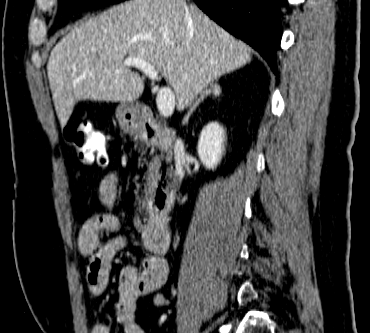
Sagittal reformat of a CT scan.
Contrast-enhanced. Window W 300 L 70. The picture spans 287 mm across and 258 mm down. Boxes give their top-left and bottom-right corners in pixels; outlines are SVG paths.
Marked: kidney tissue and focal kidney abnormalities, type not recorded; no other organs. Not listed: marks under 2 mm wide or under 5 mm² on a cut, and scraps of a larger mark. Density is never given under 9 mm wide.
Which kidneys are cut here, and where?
Right kidney tissue: x1=196 y1=123 x2=227 y2=171.
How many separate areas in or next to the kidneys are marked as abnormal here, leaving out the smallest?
None.
The right kidney shows no marked focal abnormality here.